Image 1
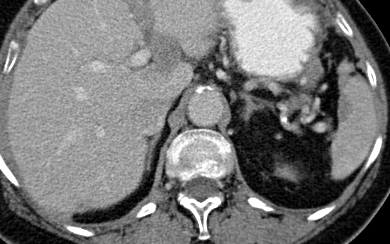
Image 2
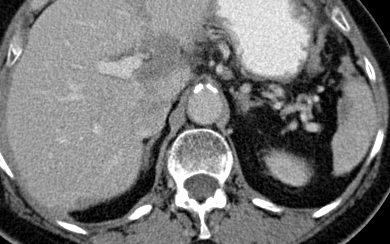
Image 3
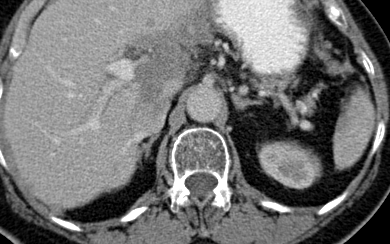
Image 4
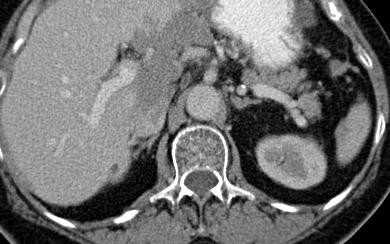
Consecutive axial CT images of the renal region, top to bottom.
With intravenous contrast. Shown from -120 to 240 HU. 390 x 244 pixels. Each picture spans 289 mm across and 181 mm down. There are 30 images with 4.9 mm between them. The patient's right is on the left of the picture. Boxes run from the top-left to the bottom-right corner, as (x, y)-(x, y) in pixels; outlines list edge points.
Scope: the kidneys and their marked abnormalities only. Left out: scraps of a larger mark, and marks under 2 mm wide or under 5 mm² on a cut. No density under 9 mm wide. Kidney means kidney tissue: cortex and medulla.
The left kidney comes into view on image 2. Image 2: left kidney (266, 151)-(310, 187). No abnormality is marked on images 1 to 4.
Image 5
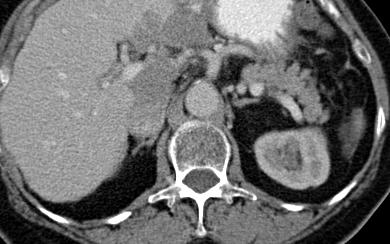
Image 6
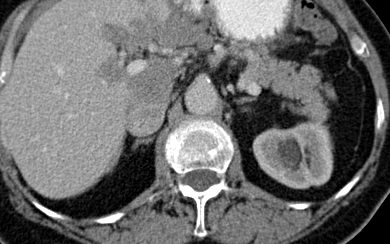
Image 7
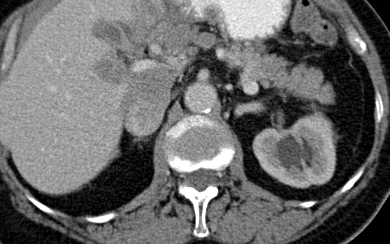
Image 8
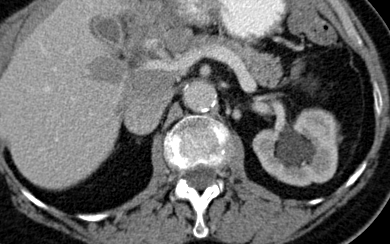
On image 7, left kidney (251, 114)-(338, 190). No abnormality is marked on images 5 to 8.
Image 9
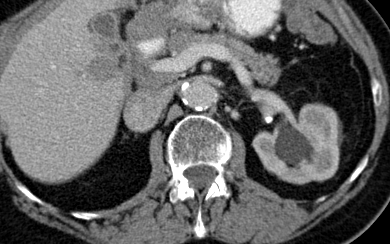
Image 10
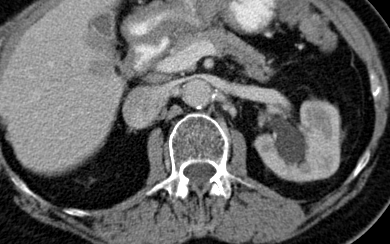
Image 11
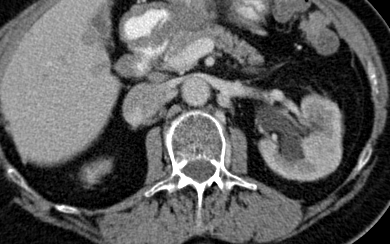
The right kidney comes into view on image 11. Image 10: left kidney (253, 98)-(343, 184). Images 9 to 11: no abnormality recorded.
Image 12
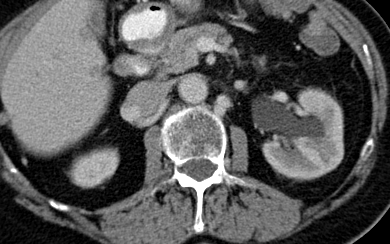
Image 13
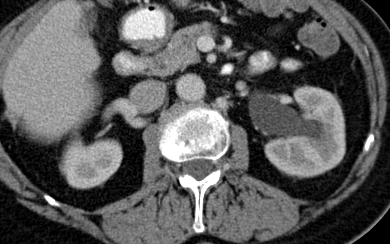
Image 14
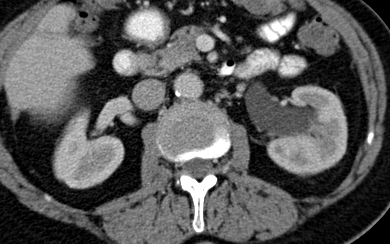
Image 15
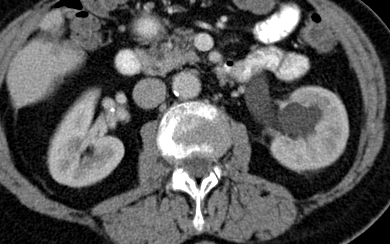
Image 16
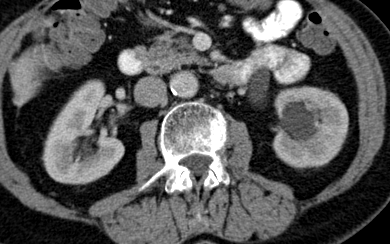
Image 13: right kidney (59, 137)-(124, 191) and left kidney (263, 84)-(348, 180). Images 12 to 16: no abnormality recorded.
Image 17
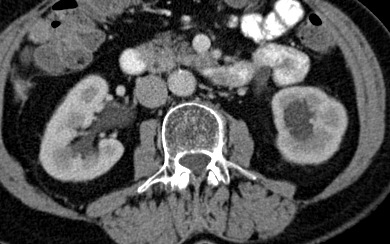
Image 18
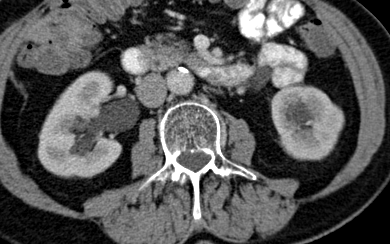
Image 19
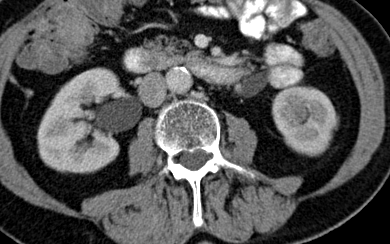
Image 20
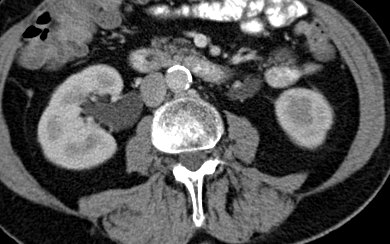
On image 17, right kidney (37, 73)-(126, 183) and left kidney (270, 84)-(350, 167). No abnormality is marked on images 17 to 20.
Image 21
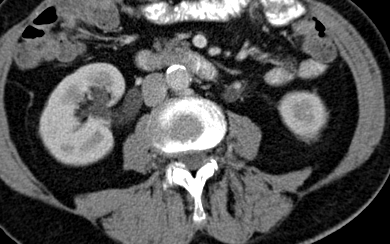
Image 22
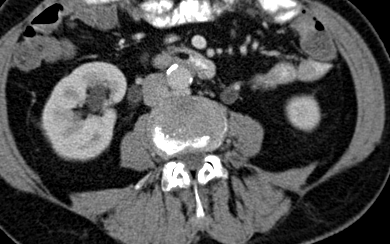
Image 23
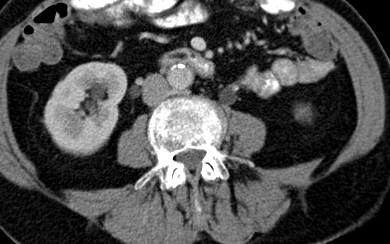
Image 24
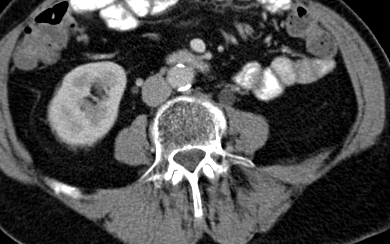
On image 24, right kidney (47, 60)-(128, 148). Images 21 to 24: no abnormality recorded. Left kidney: last seen on image 23.
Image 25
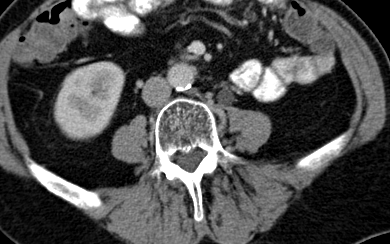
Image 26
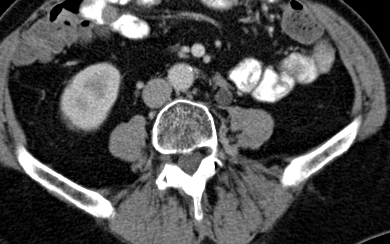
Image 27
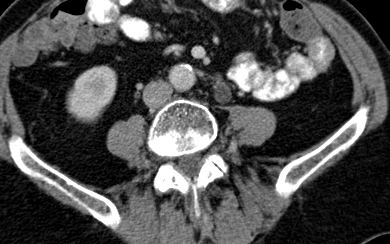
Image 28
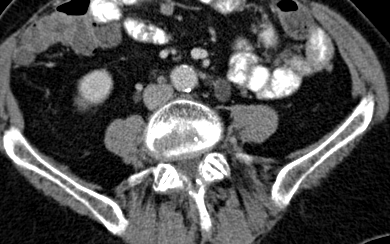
Image 26: right kidney (59, 62)-(122, 131). Images 25 to 28: no abnormality recorded.
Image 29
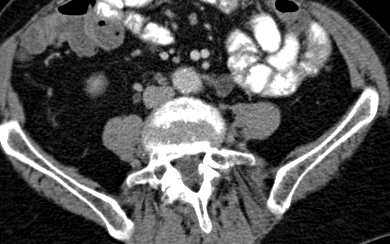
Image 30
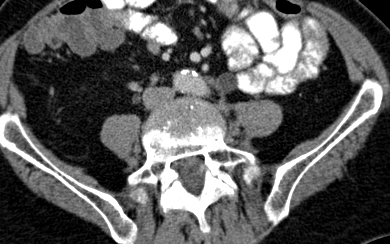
Images 29 to 30: no abnormality recorded. The right kidney ends on image 29.
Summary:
The right kidney has about 170 mL of tissue and no marked abnormalities.
The left kidney measures about 12 cm from pole to pole (tissue volume about 180 mL), with no marked abnormalities.